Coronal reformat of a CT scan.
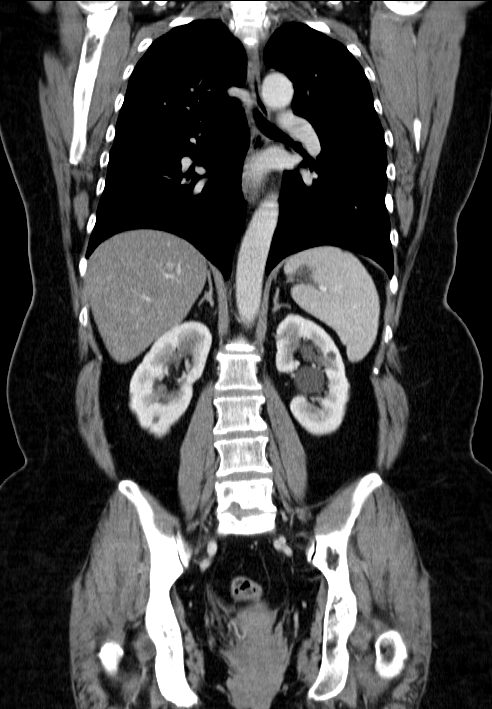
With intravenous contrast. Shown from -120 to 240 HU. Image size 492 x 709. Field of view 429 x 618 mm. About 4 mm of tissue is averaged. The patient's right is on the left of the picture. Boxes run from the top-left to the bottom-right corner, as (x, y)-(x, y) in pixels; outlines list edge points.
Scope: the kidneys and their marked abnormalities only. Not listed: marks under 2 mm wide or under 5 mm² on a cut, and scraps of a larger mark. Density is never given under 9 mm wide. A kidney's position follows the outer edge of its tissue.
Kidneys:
Right kidney tissue: outline (189, 321) (201, 322) (207, 327) (211, 333) (211, 347) (206, 359) (202, 376) (191, 386) (191, 397) (188, 407) (181, 417) (167, 432) (163, 436) (159, 436) (145, 429) (141, 425) (135, 413) (130, 408) (131, 379) (137, 367) (140, 365) (146, 354) (150, 351) (154, 343) (166, 332) (176, 326) (179, 326). Left kidney tissue: outline (291, 314) (301, 315) (306, 319) (315, 322) (324, 329) (324, 331) (334, 341) (344, 363) (345, 374) (350, 388) (348, 393) (348, 400) (345, 407) (345, 413) (342, 422) (334, 432) (328, 434) (315, 435) (308, 432) (298, 422) (290, 409) (290, 403) (292, 399) (296, 396) (304, 396) (309, 403) (313, 404) (316, 407) (319, 407) (321, 405) (322, 400) (328, 390) (328, 378) (326, 368) (322, 363) (321, 352) (319, 350) (311, 348) (312, 343) (309, 339) (301, 339) (299, 341) (299, 348) (293, 354) (295, 370) (291, 373) (282, 373) (278, 370) (276, 366) (277, 329) (286, 316).
8 by 6 mm focal lesion of the right kidney, lower pole, at (151, 416)-(161, 425).
Area marked in the left renal sinus, at (294, 365)-(324, 395); possibly part of the collecting system rather than a lesion; attenuation near 10 HU, close to water in density, hypodense to the adjacent parenchyma (120 HU).
The left kidney has a focal lesion of 10 by 8 mm, lateral part, at (325, 350)-(338, 361).